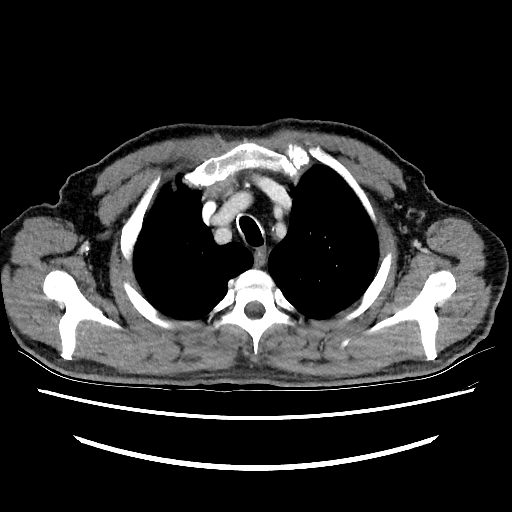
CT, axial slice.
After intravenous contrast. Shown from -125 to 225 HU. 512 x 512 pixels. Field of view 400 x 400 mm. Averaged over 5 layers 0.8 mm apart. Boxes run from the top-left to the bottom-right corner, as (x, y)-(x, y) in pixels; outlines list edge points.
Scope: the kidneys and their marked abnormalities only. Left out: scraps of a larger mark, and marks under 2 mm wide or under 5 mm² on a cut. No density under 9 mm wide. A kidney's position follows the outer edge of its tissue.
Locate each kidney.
This slice is roughly 20 cm above the level of the kidneys and shows no kidney.
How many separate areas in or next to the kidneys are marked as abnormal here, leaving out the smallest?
None.